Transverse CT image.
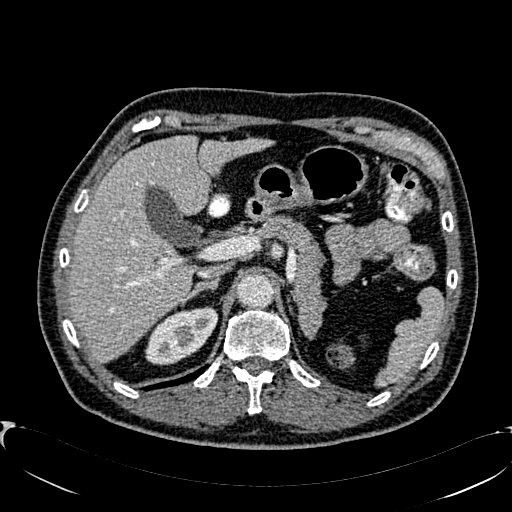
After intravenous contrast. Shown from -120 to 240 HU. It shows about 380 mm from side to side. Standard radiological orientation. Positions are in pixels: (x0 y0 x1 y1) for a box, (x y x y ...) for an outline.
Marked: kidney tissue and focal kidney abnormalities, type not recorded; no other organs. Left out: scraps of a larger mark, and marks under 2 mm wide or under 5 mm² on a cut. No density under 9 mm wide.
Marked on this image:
The right renal parenchyma is at (145 307 219 366), at the level of its upper third. The left kidney is not seen on this cut.
No focal abnormality is marked in the right kidney on this image.